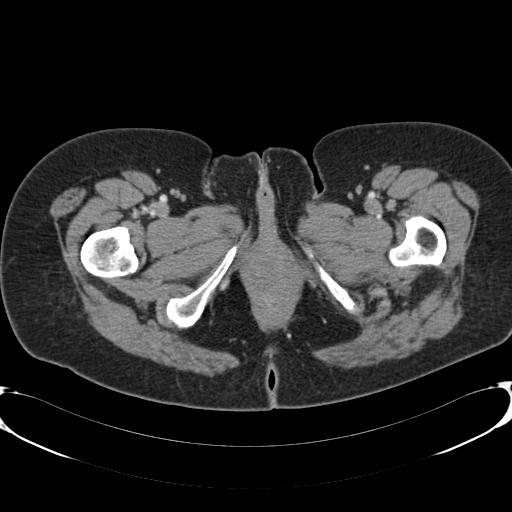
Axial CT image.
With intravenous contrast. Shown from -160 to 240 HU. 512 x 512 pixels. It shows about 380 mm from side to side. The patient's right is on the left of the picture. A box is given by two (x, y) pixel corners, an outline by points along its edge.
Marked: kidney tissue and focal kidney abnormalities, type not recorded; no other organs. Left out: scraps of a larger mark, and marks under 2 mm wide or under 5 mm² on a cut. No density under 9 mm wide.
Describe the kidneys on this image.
The slice lies below the level of the kidney, by roughly 21 cm; no kidney tissue is cut.